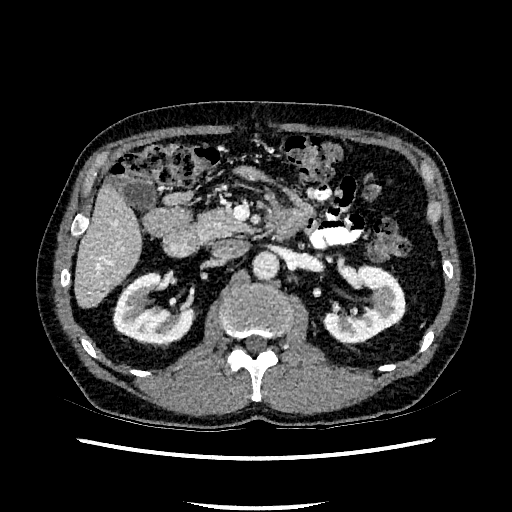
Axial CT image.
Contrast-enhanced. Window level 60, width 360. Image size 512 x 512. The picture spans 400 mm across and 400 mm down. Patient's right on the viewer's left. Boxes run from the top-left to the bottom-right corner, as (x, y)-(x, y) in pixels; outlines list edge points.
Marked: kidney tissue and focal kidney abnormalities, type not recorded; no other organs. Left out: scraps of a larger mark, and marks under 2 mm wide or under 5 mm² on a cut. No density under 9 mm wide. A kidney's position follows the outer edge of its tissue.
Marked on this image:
Right kidney tissue: outline (153, 273) (160, 275) (160, 288) (155, 289) (147, 295) (147, 301) (145, 307) (143, 308) (144, 311) (166, 311) (173, 315) (179, 314) (180, 312) (187, 310) (188, 308) (193, 308) (196, 311) (192, 324) (189, 327) (186, 334) (168, 344) (150, 344) (141, 342) (137, 339) (133, 339) (126, 334) (120, 333) (116, 329) (114, 323) (115, 307) (118, 305) (119, 298) (122, 295) (124, 289) (127, 288) (128, 285) (130, 285) (134, 280) (140, 278) (143, 275), at the level of its interpolar region. Left kidney tissue: outline (362, 266) (372, 266) (373, 268) (379, 268) (387, 271) (397, 280) (405, 298) (405, 313) (398, 323) (390, 326) (383, 332) (375, 335) (374, 337) (366, 340) (365, 342) (343, 343) (329, 333) (329, 331) (326, 329) (324, 317) (326, 314) (332, 314) (333, 312) (343, 317) (360, 316) (364, 313) (366, 308) (371, 308) (374, 306) (371, 298) (371, 290) (364, 285) (364, 283) (357, 275) (358, 269), cut through its interpolar region.
No focal abnormality is marked in either kidney on this image.